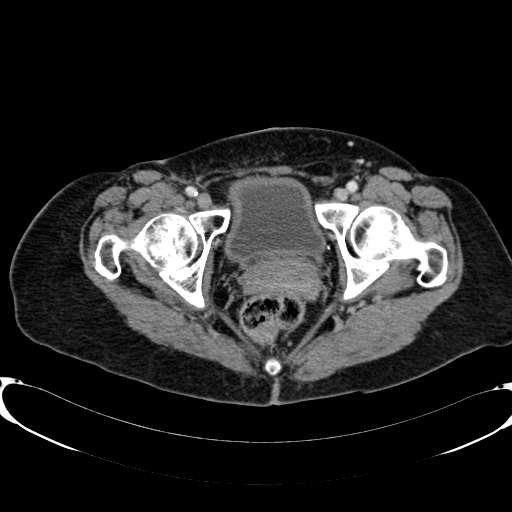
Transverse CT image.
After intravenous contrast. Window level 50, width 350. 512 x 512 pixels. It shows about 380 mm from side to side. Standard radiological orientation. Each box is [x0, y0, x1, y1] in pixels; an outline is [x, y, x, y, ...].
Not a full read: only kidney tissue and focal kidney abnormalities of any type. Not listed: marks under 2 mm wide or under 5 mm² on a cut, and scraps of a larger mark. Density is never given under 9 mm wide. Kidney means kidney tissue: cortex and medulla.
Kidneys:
This slice is about 16 cm below the level of the kidneys and shows no kidney.